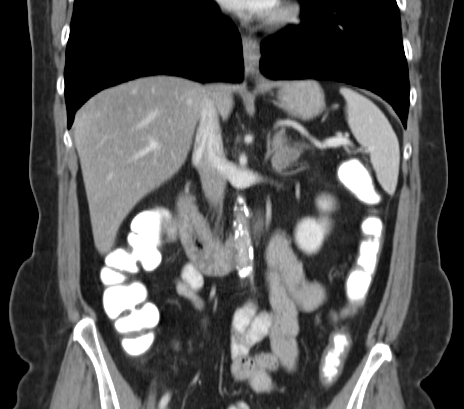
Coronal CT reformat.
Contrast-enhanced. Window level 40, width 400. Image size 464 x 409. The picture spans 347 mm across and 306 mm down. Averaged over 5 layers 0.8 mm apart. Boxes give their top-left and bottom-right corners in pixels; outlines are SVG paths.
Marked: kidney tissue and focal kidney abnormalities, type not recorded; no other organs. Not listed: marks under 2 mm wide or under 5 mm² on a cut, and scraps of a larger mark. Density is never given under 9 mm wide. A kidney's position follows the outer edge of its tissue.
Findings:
Right kidney x1=164 y1=220 x2=180 y2=239. Left kidney tissue: in two parts, outline M313 217L327 219L328 225L330 229L325 235L322 242V246L318 251L316 253H305L300 249L294 240L295 227L301 219Z and outline M320 195H331V197L335 199L333 202L332 210L327 211L325 213H322L320 211L317 206V199Z.
No lesion is recorded in either kidney on this cut.